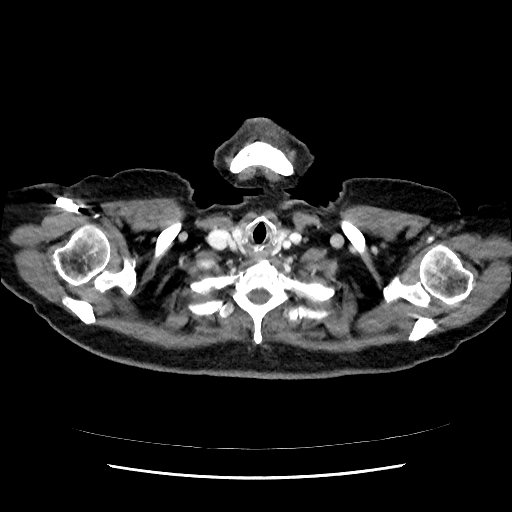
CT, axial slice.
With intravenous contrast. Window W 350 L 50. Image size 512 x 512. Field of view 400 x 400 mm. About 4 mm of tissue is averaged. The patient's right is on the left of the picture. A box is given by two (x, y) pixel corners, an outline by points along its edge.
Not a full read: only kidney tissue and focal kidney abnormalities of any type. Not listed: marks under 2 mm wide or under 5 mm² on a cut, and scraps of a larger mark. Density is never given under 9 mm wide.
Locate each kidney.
This slice is roughly 21 cm above the level of the kidneys and shows no kidney.
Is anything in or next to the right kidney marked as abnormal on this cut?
No.
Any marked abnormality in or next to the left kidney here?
No.